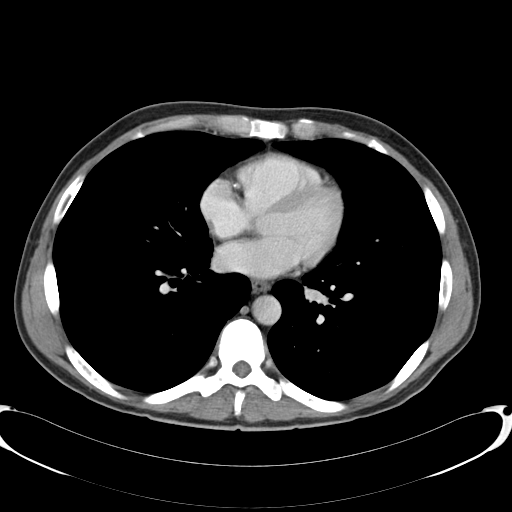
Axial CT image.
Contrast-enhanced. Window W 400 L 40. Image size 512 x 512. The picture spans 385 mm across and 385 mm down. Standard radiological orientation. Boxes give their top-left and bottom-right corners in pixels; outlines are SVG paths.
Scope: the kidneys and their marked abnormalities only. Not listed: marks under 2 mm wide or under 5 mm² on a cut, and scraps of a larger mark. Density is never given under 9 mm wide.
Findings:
This slice is roughly 12 cm above the level of the kidneys and shows no kidney.